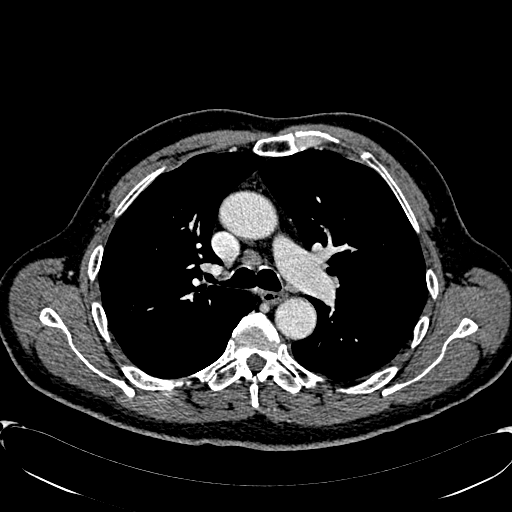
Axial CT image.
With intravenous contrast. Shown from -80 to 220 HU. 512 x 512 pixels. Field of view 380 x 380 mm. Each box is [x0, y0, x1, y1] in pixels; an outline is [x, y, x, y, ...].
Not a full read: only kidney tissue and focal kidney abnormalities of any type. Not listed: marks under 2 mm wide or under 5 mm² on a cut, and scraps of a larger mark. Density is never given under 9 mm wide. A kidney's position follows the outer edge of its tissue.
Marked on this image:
No kidney is on this slice, which lies roughly 17 cm above the level of the kidney.